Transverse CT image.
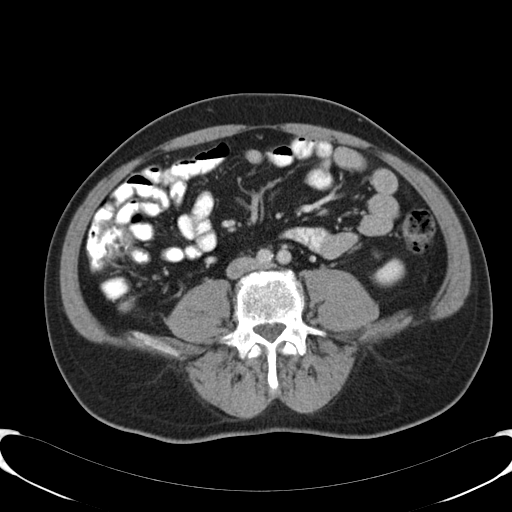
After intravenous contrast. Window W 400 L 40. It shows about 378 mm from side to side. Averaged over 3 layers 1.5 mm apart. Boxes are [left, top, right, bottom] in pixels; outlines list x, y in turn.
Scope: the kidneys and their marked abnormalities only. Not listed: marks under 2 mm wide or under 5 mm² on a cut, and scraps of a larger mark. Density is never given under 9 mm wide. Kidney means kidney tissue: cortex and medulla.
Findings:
The right kidney is not seen on this cut. Left kidney tissue: outline [391, 260, 400, 260, 401, 261, 402, 264, 404, 265, 404, 274, 402, 275, 400, 279, 391, 284, 381, 284, 377, 282, 374, 278, 375, 274, 377, 273, 378, 270, 381, 269, 383, 265, 385, 265], at the level of its lower third.
Left renal abnormality, at [374, 251, 382, 259]; only its edge is cut here.